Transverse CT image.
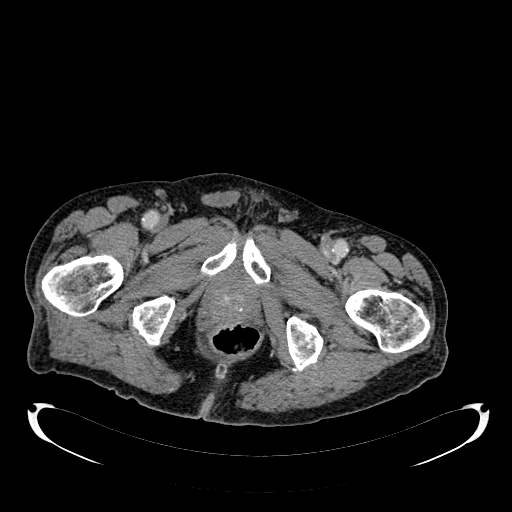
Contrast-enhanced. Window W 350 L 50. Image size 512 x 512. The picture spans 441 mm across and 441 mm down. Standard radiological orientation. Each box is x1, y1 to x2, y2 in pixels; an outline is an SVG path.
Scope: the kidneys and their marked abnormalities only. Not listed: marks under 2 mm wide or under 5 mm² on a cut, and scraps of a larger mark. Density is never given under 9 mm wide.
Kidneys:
The slice lies below the level of the kidneys, by about 17 cm; no kidney tissue is cut.